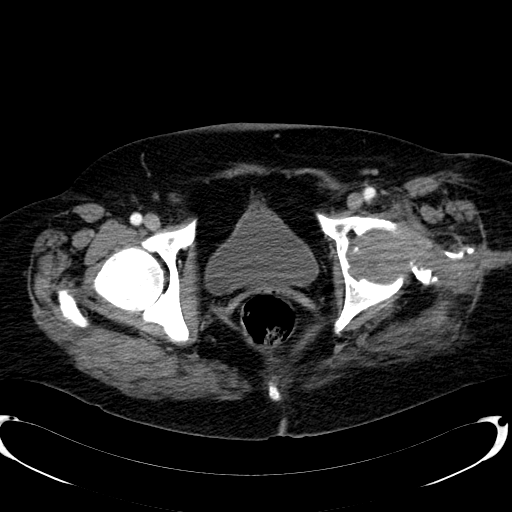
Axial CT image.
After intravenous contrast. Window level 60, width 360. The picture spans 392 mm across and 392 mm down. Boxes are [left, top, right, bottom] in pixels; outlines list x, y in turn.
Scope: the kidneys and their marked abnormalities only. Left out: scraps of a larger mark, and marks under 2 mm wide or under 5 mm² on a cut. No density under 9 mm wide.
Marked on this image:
The slice lies below the level of the kidneys, by roughly 19 cm; no kidney tissue is cut.